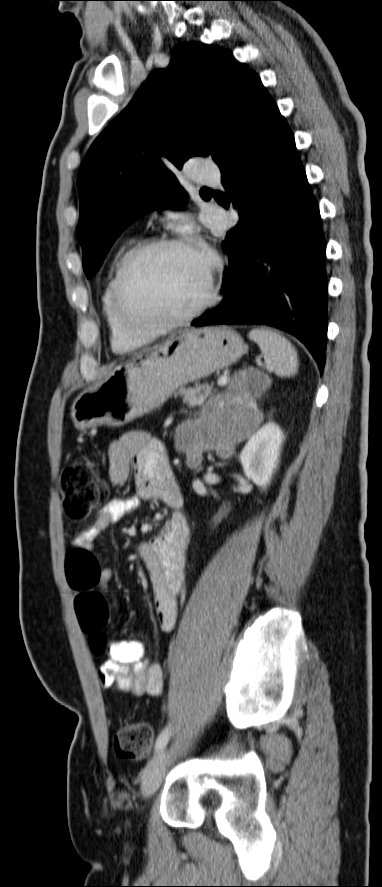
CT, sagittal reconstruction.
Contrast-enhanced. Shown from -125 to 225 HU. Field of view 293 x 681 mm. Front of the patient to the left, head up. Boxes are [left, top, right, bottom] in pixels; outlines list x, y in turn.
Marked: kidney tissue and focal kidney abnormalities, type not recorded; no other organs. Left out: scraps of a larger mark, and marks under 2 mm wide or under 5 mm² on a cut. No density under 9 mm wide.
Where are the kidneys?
Left kidney [238, 420, 285, 489].
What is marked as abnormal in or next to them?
The left kidney shows no marked focal abnormality here.